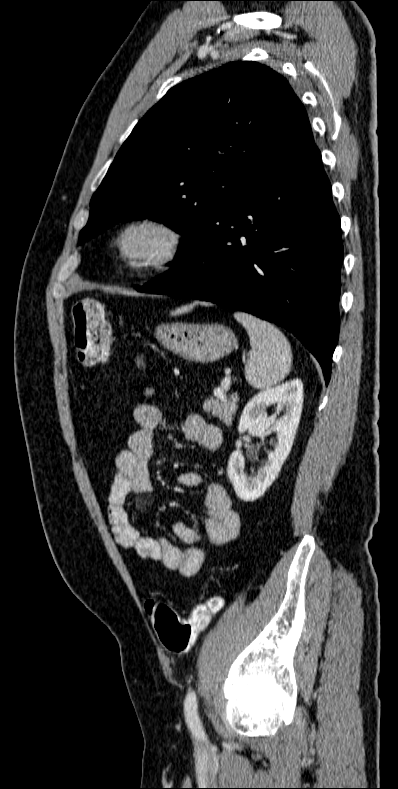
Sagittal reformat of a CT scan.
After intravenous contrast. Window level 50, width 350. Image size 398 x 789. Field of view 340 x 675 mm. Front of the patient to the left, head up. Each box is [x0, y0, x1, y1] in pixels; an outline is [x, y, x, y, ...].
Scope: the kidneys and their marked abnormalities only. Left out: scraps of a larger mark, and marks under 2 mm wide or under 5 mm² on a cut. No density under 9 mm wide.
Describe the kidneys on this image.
Left kidney tissue: [225, 377, 305, 503].
No lesion is recorded in the left kidney on this cut.